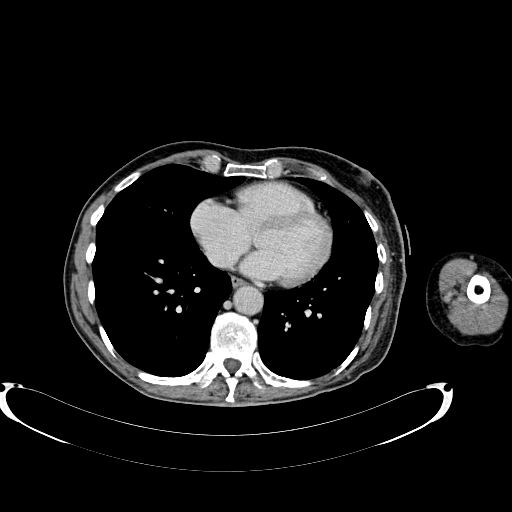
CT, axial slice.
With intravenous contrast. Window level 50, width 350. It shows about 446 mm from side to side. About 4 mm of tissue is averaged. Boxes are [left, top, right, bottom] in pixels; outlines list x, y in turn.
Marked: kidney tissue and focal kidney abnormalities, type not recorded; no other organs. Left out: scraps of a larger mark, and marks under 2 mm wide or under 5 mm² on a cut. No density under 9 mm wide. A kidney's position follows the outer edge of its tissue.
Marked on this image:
No kidney is on this slice, which lies about 9 cm above the level of the kidneys.